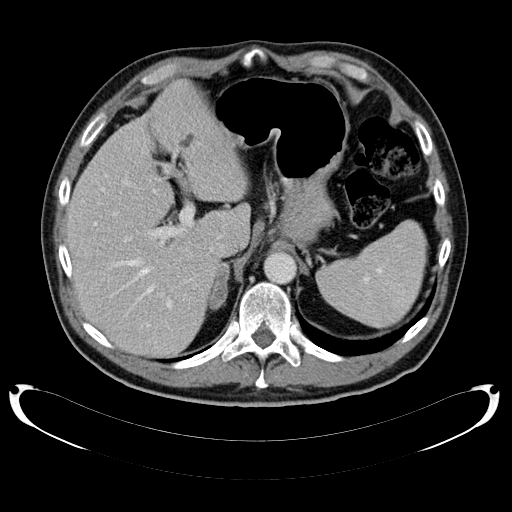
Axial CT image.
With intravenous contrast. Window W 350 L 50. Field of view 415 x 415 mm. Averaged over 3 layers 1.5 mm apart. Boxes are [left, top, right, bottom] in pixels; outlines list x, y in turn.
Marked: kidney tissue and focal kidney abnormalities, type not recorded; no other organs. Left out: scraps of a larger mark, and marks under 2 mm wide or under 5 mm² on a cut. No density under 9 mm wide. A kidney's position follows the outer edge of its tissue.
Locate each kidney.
This slice is about 3 cm above the level of the kidneys and shows no kidney.
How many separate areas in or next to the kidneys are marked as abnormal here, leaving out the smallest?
None.